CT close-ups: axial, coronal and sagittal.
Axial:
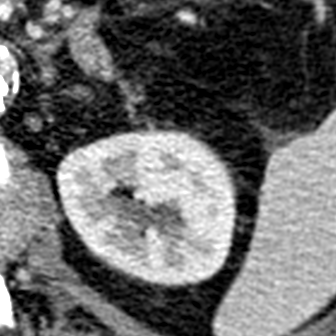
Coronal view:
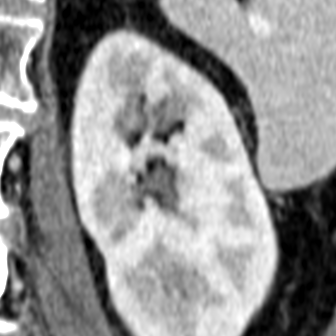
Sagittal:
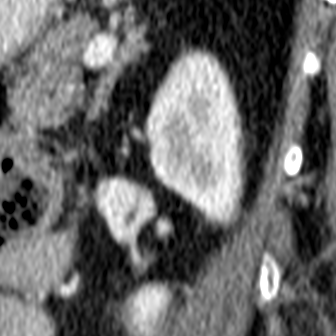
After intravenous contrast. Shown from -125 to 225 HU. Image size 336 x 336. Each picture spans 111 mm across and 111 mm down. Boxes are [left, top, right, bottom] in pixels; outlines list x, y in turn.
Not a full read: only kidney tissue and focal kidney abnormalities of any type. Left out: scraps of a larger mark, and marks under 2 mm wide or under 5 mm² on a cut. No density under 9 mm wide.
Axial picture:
The left renal parenchyma is at [55, 127, 241, 287]; the slice crosses its upper third.
No focal abnormality is marked in the left kidney on this image.
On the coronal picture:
The left renal parenchyma is at [67, 23, 282, 335].
No focal abnormality is recorded in the left kidney on this cut.
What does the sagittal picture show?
Left kidney tissue: in two parts, outline [146, 285, 164, 286, 172, 296, 172, 301, 168, 305, 163, 319, 157, 325, 151, 335, 133, 335, 127, 320, 127, 304, 131, 297] and outline [188, 53, 209, 54, 220, 64, 229, 77, 229, 82, 237, 105, 238, 119, 241, 122, 242, 191, 234, 215, 229, 220, 225, 221, 212, 221, 208, 219, 184, 198, 161, 184, 155, 176, 151, 164, 149, 146, 145, 134, 146, 122, 149, 118, 155, 96, 166, 77, 180, 58].
No focal abnormality is recorded in the left kidney on this cut.